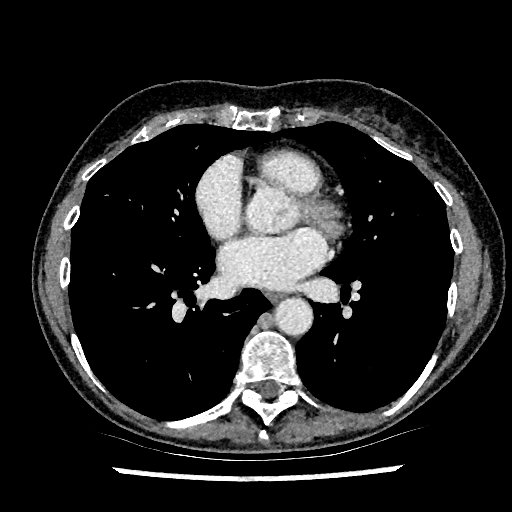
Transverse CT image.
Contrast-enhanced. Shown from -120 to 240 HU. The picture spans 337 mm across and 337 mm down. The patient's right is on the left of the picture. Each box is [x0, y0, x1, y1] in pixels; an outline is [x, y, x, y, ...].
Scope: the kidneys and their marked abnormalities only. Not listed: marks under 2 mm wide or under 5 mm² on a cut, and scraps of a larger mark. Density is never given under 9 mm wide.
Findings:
This slice is roughly 11 cm above the level of the kidneys and shows no kidney.